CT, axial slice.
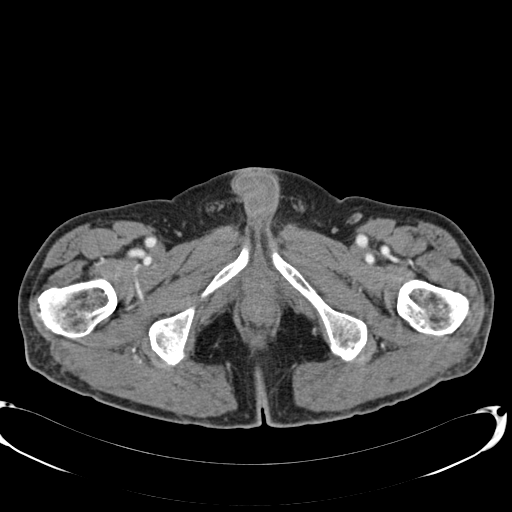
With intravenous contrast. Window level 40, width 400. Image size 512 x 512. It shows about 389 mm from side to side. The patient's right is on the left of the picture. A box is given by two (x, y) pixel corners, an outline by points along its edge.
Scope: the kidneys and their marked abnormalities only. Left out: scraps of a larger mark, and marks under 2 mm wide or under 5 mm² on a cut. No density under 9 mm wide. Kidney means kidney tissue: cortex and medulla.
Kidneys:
The slice lies below the level of the kidney, by roughly 22 cm; no kidney tissue is cut.